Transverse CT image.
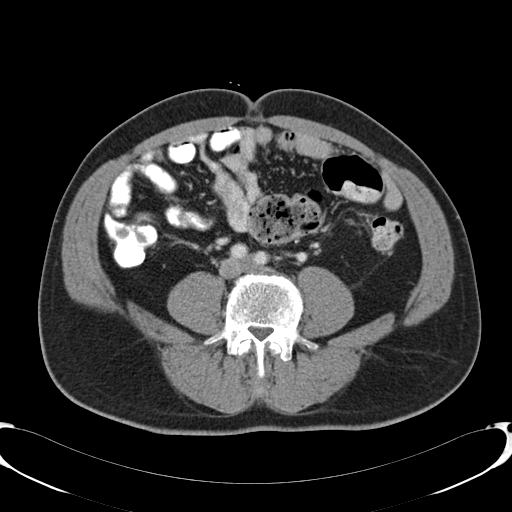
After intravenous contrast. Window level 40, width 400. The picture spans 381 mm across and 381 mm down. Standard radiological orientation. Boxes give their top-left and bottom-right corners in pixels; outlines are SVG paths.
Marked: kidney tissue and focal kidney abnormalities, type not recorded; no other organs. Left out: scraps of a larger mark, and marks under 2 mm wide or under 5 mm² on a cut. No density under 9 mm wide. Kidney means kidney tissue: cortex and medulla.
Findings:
This slice is about 4 cm below the level of the kidneys and shows no kidney.